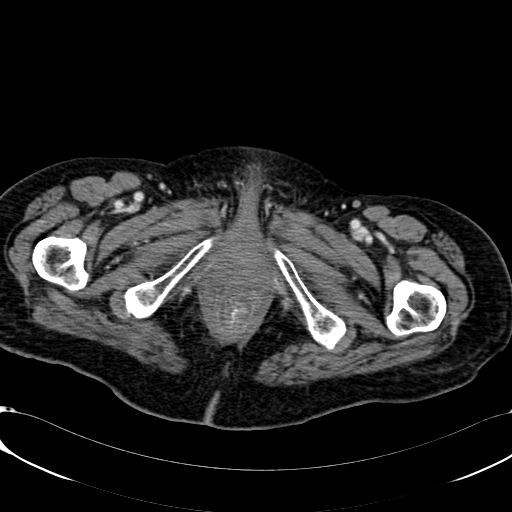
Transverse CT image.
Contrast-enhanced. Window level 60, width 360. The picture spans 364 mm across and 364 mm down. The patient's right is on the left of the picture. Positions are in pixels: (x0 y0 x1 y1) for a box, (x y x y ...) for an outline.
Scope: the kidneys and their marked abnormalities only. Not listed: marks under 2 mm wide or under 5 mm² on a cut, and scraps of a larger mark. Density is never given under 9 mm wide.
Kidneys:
No kidney is on this slice, which lies roughly 20 cm below the level of the kidneys.